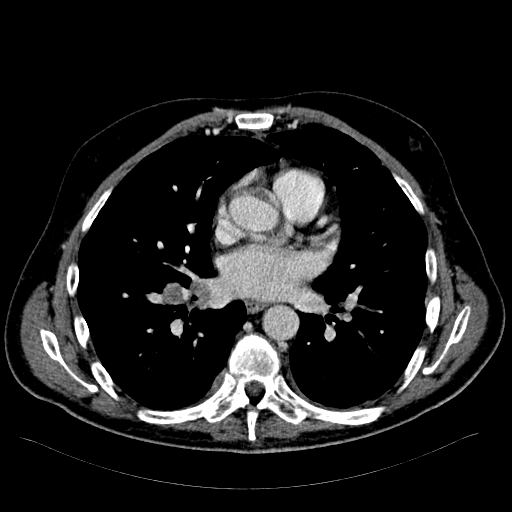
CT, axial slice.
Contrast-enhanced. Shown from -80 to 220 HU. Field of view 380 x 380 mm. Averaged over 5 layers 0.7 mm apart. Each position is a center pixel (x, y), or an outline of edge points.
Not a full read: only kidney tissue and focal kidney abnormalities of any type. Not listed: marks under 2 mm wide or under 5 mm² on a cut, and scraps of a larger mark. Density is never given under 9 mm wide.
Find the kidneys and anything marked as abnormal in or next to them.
This slice is roughly 13 cm above the level of the kidneys and shows no kidney.